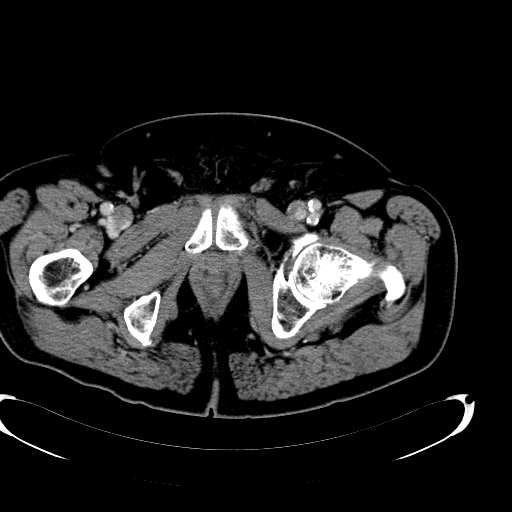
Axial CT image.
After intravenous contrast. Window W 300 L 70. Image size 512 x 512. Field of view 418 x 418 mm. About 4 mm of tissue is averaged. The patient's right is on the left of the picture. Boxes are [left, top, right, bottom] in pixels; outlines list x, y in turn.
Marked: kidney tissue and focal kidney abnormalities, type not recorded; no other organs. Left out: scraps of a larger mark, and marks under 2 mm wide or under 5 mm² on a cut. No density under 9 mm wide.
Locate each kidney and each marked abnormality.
The slice lies below the level of the kidneys, by roughly 18 cm; no kidney tissue is cut.